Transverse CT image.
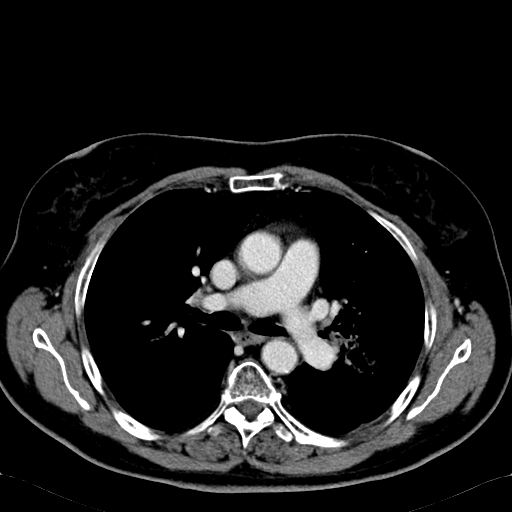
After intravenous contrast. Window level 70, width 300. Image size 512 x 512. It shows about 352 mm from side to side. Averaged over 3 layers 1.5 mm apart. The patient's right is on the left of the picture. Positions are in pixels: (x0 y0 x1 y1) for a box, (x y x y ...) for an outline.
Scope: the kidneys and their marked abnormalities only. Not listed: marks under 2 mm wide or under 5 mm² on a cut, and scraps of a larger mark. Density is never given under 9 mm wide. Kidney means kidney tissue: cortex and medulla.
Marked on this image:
No kidney is on this slice, which lies roughly 16 cm above the level of the kidney.